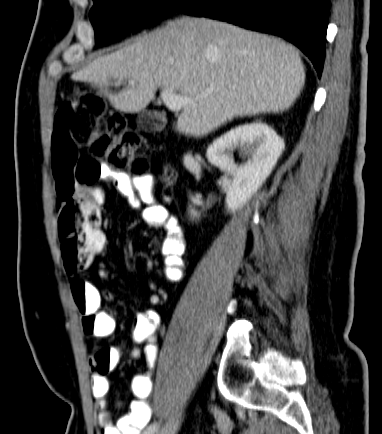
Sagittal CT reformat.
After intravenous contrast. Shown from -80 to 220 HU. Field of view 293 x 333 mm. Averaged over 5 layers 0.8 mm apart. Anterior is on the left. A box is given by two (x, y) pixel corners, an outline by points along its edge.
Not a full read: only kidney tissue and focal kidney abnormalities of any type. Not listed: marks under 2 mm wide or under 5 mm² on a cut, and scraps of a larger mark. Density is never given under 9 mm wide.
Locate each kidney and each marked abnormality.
Right kidney tissue: outline (257, 120) (265, 123) (275, 131) (278, 136) (282, 139) (282, 154) (272, 172) (253, 197) (242, 206) (231, 210) (227, 205) (227, 195) (224, 186) (224, 172) (216, 166) (213, 166) (208, 161) (207, 151) (209, 146) (216, 139) (224, 135) (228, 131) (244, 123) (251, 123).
No lesion is recorded in the right kidney on this cut.